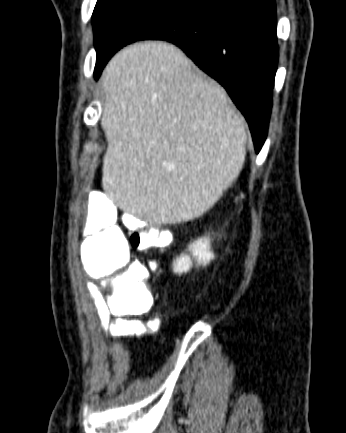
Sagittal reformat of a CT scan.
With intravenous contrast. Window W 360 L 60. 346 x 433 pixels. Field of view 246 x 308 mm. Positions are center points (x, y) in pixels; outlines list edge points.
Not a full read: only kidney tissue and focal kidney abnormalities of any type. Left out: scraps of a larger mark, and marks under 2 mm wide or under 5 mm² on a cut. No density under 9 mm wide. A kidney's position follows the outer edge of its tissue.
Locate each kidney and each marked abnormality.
Right kidney tissue: in two parts, outline (183, 255) (187, 255) (190, 258) (191, 266) (186, 274) (174, 274) (173, 272) (173, 268) (175, 265) (174, 260) (179, 259) and outline (197, 239) (203, 241) (207, 241) (209, 243) (209, 246) (212, 251) (212, 259) (207, 264) (200, 264) (198, 262) (194, 261) (194, 259) (190, 253) (190, 247) (193, 241).
No focal abnormality is marked in the right kidney on this image.